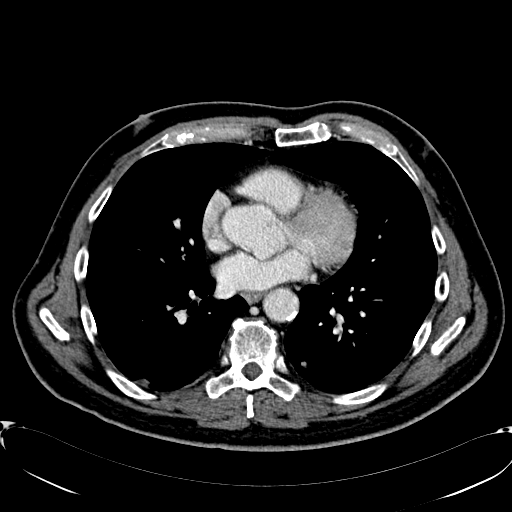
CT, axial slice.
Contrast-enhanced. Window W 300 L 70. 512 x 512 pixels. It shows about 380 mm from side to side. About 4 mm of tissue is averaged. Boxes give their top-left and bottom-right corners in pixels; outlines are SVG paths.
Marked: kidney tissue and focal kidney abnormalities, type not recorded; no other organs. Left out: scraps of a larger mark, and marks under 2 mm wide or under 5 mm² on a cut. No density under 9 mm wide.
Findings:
This slice is about 11 cm above the level of the kidney and shows no kidney.